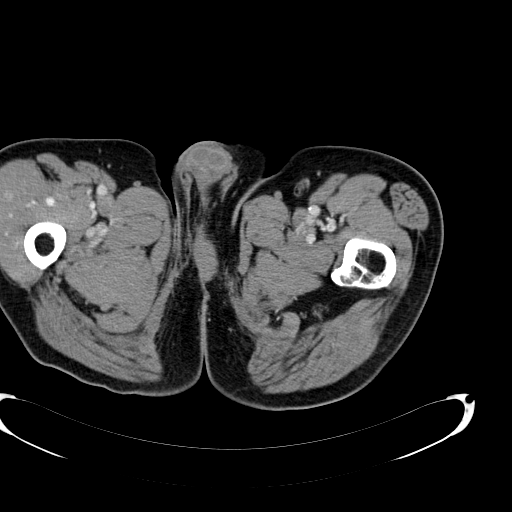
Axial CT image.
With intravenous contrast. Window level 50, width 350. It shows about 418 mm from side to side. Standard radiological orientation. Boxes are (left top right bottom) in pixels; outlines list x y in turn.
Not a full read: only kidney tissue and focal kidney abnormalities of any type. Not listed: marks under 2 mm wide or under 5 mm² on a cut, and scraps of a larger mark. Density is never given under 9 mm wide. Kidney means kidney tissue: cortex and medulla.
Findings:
No kidney is on this slice, which lies about 23 cm below the level of the kidneys.